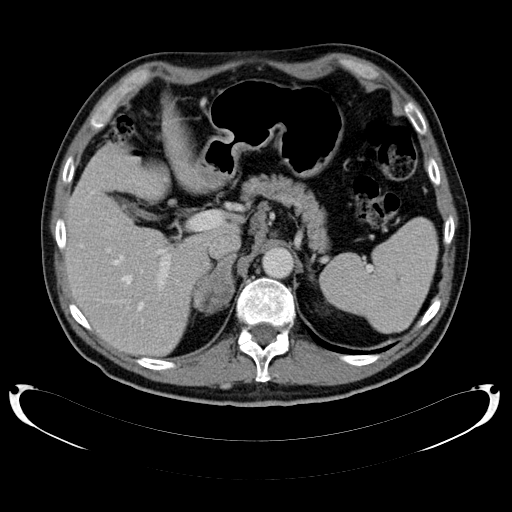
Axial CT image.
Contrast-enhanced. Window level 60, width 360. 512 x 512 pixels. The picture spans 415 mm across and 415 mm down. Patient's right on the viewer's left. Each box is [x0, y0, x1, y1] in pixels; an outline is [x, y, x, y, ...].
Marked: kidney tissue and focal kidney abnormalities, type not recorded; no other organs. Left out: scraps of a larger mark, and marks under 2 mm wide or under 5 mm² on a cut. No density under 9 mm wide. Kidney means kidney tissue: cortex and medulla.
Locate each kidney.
No kidney is on this slice, which lies less than 3 cm above the level of the kidneys.
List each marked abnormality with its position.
None.